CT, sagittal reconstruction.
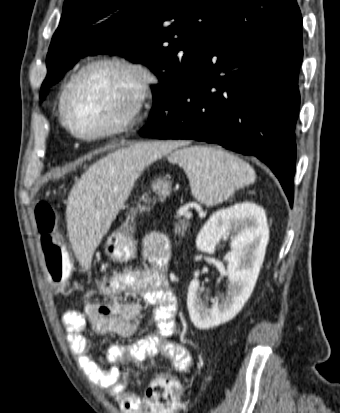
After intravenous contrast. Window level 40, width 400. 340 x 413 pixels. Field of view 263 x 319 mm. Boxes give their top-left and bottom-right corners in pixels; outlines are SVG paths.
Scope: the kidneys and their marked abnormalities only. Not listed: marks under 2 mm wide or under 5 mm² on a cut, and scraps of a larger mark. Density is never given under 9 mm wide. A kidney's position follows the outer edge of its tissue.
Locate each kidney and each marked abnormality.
Left kidney tissue: outline M244 201L257 203L264 209L267 215L269 226L267 248L265 250L263 264L260 269L258 279L255 283L253 293L247 300L241 311L232 320L210 330H198L194 327L189 317L187 303V292L189 283L194 277L198 278L202 287L201 297L203 300L206 301L207 304H211L215 297L222 298L227 295L228 253L231 248L232 239L230 237H226L219 244L215 251L210 253L197 249V234L207 219L213 213L223 207H230L234 203H241Z.
The left kidney shows no marked focal abnormality here.